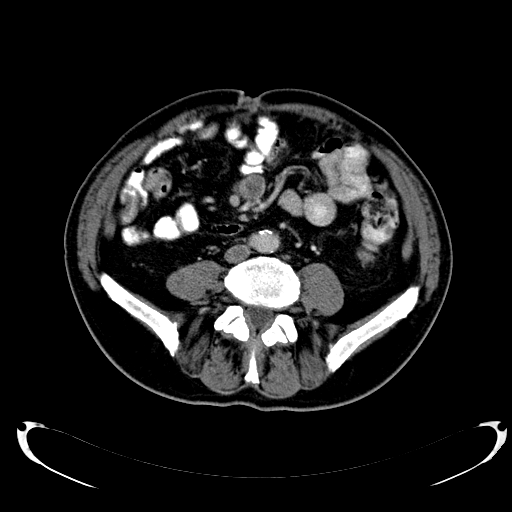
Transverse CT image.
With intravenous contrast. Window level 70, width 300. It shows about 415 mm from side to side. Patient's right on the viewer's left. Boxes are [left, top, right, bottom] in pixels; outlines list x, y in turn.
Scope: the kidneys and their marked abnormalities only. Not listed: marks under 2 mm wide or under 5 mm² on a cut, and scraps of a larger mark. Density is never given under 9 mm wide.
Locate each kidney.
This slice is less than 3 cm below the level of the kidneys and shows no kidney.
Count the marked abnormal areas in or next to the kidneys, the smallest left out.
None.